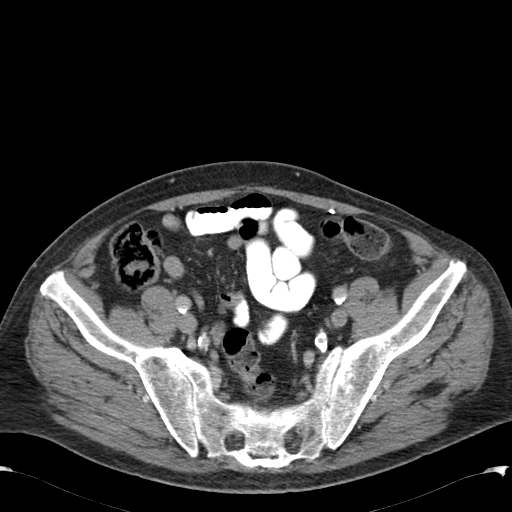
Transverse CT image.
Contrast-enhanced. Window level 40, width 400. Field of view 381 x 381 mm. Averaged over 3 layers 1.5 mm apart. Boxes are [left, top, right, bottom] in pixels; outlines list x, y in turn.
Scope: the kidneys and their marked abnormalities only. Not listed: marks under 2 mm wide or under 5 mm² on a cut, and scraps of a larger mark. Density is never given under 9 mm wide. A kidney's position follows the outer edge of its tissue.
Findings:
This slice is roughly 11 cm below the level of the kidneys and shows no kidney.